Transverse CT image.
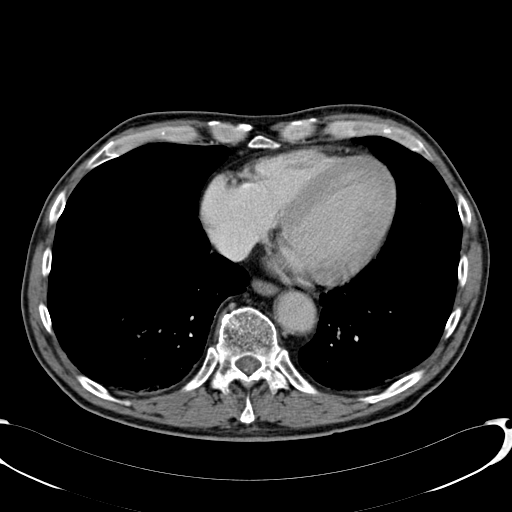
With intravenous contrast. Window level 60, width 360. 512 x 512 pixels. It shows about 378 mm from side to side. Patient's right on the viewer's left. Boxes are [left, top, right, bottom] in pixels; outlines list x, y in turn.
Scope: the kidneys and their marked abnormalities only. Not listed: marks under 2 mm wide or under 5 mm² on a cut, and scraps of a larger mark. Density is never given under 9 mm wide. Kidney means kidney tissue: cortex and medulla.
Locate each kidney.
The slice lies above the level of the kidneys, by about 8 cm; no kidney tissue is cut.
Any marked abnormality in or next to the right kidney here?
No.
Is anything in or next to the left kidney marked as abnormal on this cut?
No.